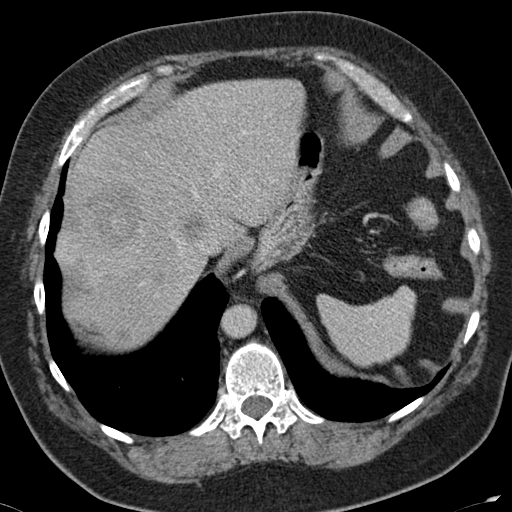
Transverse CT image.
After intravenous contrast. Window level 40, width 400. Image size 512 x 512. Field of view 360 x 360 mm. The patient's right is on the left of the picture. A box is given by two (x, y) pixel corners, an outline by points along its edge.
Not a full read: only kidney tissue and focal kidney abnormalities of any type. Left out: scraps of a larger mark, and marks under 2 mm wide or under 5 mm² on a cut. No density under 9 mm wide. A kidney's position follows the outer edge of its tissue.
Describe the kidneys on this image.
The slice lies above the level of the kidneys, by about 3 cm; no kidney tissue is cut.